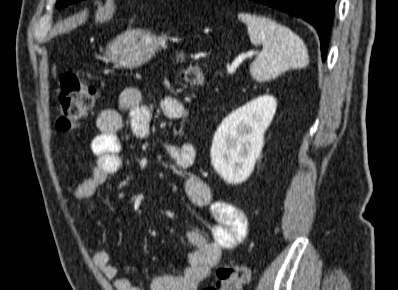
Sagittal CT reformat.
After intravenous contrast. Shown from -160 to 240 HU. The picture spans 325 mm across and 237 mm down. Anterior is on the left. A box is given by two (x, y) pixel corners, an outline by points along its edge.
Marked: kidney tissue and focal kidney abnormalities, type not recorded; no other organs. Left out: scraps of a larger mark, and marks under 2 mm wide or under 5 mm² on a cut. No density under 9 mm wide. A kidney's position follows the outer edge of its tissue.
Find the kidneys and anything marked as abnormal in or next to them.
Left kidney tissue: (209, 94)-(278, 186).
No focal lesion is recorded in the left kidney on this cut.